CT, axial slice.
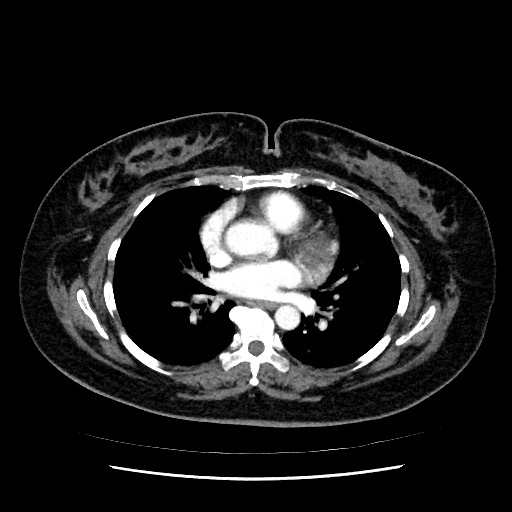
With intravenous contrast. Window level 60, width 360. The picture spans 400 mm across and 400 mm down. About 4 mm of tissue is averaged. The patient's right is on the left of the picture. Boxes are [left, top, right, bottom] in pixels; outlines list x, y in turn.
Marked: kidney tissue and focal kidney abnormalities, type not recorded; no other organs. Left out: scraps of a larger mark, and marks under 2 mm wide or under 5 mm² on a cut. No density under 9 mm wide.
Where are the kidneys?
No kidney is on this slice, which lies about 11 cm above the level of the kidneys.
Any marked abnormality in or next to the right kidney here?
No.
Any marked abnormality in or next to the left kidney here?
No.